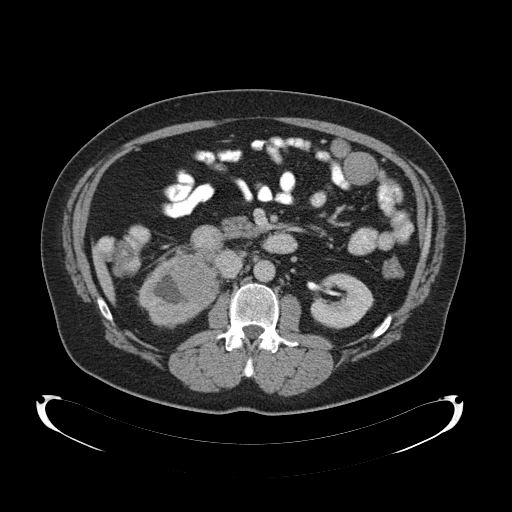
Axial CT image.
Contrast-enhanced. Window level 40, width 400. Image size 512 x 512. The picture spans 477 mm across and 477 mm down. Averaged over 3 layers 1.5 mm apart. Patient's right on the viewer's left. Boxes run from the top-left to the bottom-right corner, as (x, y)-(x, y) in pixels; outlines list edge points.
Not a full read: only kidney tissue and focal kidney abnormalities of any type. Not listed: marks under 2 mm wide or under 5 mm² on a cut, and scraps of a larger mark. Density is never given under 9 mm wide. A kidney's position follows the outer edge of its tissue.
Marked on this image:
Right kidney tissue: in two parts, outline (177, 253) (184, 253) (184, 260) (179, 266) (179, 282) (177, 286) (169, 278) (165, 278) (156, 287) (156, 293) (158, 295) (176, 302) (181, 298) (181, 293) (184, 293) (187, 294) (191, 302) (200, 305) (208, 305) (200, 310) (190, 319) (183, 322) (158, 322) (152, 318) (140, 305) (140, 288) (143, 288) (148, 278) (160, 266) and (191, 252)-(217, 273). Left kidney tissue: outline (333, 275) (355, 276) (354, 277) (364, 283) (373, 294) (373, 306) (371, 310) (360, 320) (345, 328) (329, 327) (315, 320) (311, 313) (311, 305) (316, 300) (323, 300) (328, 303) (333, 304) (336, 301) (340, 301) (345, 297) (345, 291) (337, 288) (339, 286) (338, 286) (325, 286) (325, 279).
| Finding | Site and notes | Size | Density | Location |
|---|---|---|---|---|
| focal abnormality, right kidney | medial part | 51 x 39 mm | attenuation near 65 HU, close to the kidney tissue beside it (about 65 HU) | outline (183, 255) (193, 255) (197, 257) (200, 261) (205, 263) (211, 270) (216, 271) (215, 273) (218, 277) (216, 278) (220, 281) (217, 285) (217, 292) (219, 295) (209, 304) (199, 305) (190, 302) (186, 294) (179, 292) (177, 285) (179, 281) (179, 265) (186, 259) (183, 258) |
No focal abnormality is recorded in the left kidney on this cut.